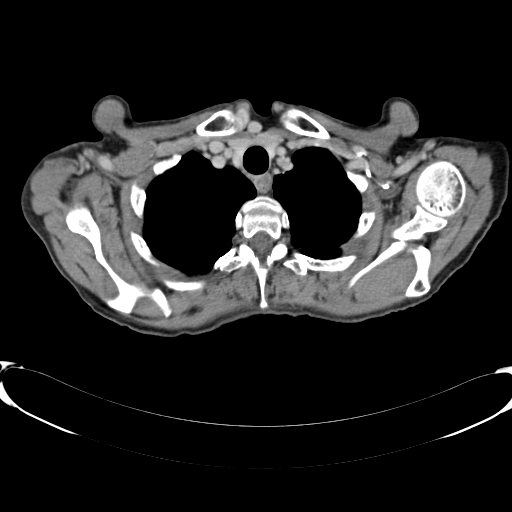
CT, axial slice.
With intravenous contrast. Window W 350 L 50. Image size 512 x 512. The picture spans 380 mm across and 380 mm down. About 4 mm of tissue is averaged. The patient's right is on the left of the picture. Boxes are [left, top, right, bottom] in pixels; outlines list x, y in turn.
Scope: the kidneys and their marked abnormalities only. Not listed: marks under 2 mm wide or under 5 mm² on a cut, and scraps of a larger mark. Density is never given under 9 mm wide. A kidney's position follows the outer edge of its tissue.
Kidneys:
This slice is about 21 cm above the level of the kidneys and shows no kidney.